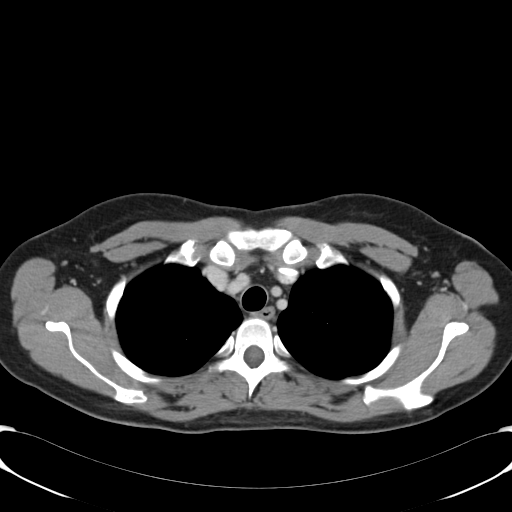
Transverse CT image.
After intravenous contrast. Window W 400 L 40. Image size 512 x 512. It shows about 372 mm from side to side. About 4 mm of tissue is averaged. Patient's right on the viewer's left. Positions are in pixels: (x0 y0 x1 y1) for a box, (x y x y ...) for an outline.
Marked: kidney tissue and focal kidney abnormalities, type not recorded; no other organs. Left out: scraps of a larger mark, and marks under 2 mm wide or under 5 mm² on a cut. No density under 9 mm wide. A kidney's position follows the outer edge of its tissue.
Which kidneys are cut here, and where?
The slice lies above the level of the kidneys, by about 18 cm; no kidney tissue is cut.
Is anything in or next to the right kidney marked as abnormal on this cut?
No.
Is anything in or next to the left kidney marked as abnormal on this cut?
No.